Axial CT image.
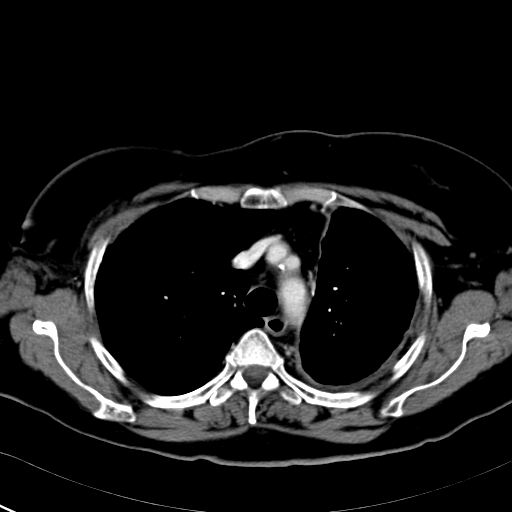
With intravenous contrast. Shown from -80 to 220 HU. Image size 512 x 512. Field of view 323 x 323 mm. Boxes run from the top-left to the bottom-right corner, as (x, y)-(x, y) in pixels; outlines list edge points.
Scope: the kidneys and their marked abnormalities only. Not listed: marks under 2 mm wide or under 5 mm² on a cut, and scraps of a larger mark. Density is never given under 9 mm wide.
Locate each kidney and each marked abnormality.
This slice is about 20 cm above the level of the kidneys and shows no kidney.